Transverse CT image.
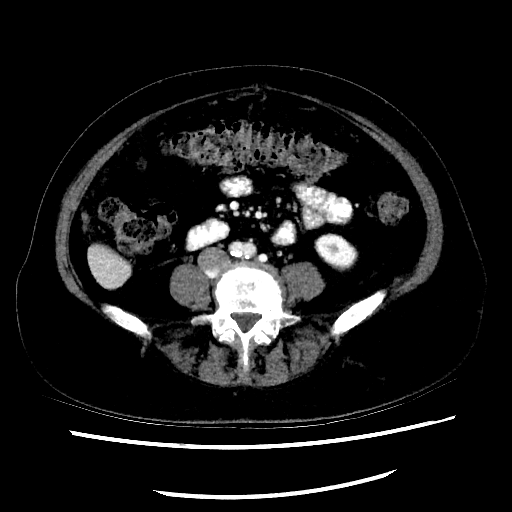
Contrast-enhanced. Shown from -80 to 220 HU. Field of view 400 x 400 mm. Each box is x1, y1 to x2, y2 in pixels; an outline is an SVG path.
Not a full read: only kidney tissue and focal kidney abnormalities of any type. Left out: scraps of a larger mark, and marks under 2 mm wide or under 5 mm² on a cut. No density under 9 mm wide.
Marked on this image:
No right kidney on this image. The left renal parenchyma is at x1=315 y1=233 x2=357 y2=270, cut through its lower pole.
No focal abnormality is marked in the left kidney on this image.